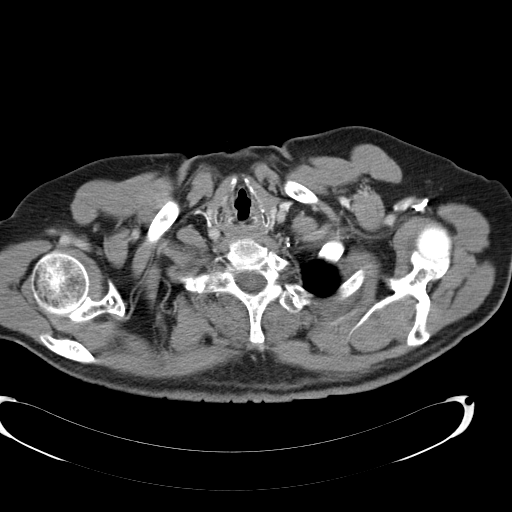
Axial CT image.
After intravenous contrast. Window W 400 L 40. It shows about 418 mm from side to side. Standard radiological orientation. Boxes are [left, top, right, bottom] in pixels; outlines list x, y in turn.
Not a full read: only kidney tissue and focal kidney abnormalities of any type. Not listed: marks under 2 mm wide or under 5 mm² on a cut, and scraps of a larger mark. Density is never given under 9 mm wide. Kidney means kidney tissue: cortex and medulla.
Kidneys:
No kidney is on this slice, which lies roughly 27 cm above the level of the kidneys.